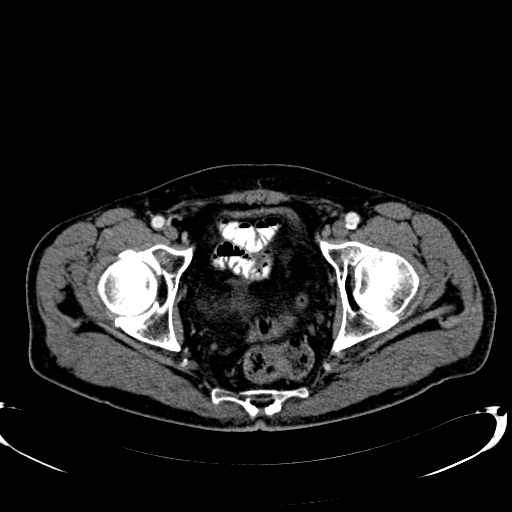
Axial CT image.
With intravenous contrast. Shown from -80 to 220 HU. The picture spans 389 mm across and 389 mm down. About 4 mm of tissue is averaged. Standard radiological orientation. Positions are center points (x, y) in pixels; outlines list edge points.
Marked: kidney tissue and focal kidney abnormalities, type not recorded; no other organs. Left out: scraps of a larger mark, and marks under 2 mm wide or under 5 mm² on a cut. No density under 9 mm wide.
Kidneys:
The slice lies below the level of the kidney, by about 16 cm; no kidney tissue is cut.